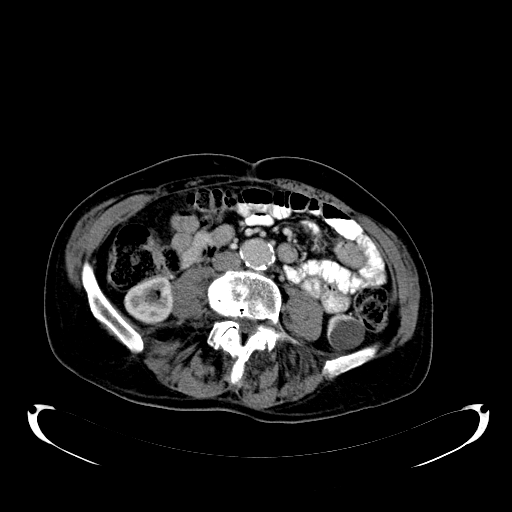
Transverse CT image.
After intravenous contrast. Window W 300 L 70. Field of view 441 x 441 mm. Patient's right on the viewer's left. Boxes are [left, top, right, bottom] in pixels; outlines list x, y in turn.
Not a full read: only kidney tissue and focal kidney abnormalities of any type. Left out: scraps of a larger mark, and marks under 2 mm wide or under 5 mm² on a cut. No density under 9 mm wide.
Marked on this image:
Right kidney tissue: outline [156, 276, 166, 277, 170, 281, 173, 298, 173, 308, 172, 312, 164, 322, 150, 325, 140, 322, 135, 317, 132, 316, 125, 308, 124, 300, 125, 296, 128, 294, 131, 288, 147, 279, 150, 279, 151, 277], cut through its lower third. Left kidney tissue: outline [334, 316, 348, 316, 350, 318, 349, 320, 344, 320, 339, 323, 337, 327, 331, 332, 330, 337, 327, 337, 327, 329, 329, 328, 330, 319], at the level of its lower third.
3.3 x 2.6 cm focal abnormality of the left kidney, at [328, 317, 366, 351]; average density 15 HU, close to water in density.
No focal abnormality is recorded in the right kidney on this cut.